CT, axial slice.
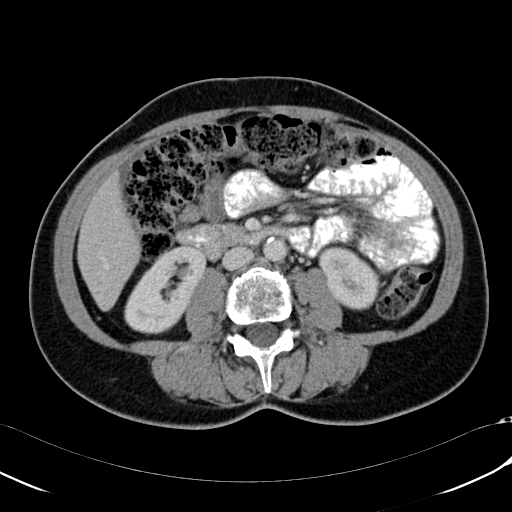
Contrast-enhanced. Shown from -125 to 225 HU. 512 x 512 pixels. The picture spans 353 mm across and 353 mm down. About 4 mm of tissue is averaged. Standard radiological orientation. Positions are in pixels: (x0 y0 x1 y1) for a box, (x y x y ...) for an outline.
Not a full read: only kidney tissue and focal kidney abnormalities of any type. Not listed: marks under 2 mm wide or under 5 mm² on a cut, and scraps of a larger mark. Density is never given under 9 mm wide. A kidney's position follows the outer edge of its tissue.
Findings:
Right kidney (123 245 208 334); the slice crosses its lower pole. Left kidney tissue: (318 246 381 310), at the level of its lower pole.
No focal abnormality is marked in either kidney on this image.